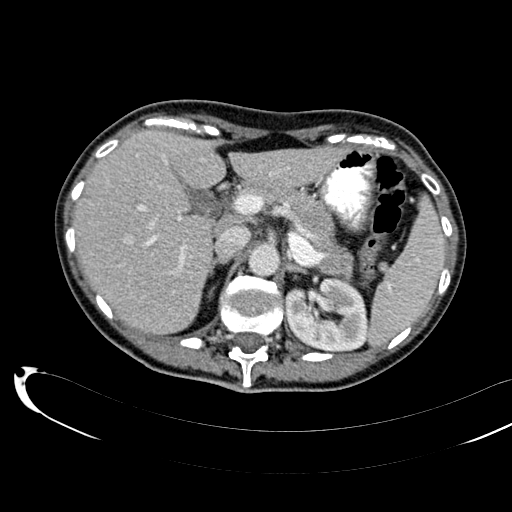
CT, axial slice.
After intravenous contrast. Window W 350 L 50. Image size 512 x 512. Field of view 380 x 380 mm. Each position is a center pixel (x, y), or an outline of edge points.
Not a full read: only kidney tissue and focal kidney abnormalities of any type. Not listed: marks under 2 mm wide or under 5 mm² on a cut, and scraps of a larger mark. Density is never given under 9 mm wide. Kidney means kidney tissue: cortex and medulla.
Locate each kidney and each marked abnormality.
The right kidney ends at about this level. Left kidney tissue: outline (325, 279) (341, 280) (342, 282) (356, 288) (358, 293) (361, 295) (362, 301) (364, 302) (366, 318) (368, 319) (368, 330) (366, 331) (365, 344) (362, 345) (360, 348) (347, 351) (329, 351) (316, 349) (312, 346) (303, 344) (296, 337) (294, 332) (290, 329) (288, 320) (286, 319) (286, 295) (291, 290) (305, 291) (307, 308) (307, 309) (309, 306) (310, 312) (313, 313) (314, 316) (318, 318) (320, 321) (331, 321) (336, 323) (339, 323) (341, 321) (341, 316) (332, 307) (330, 307) (329, 301) (326, 299) (326, 297) (323, 295) (321, 291) (321, 283); the slice crosses its mid portion.
No focal abnormality is marked in the left kidney on this image.